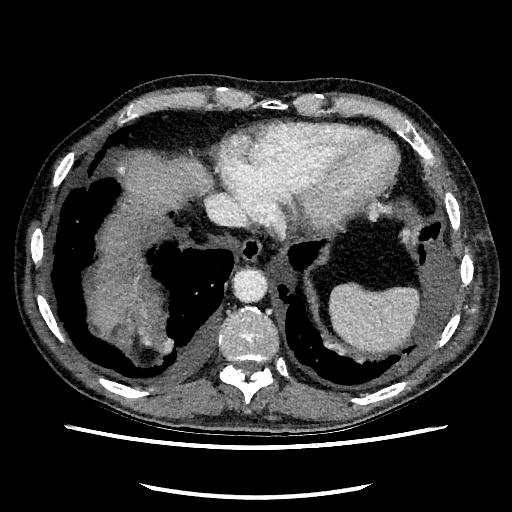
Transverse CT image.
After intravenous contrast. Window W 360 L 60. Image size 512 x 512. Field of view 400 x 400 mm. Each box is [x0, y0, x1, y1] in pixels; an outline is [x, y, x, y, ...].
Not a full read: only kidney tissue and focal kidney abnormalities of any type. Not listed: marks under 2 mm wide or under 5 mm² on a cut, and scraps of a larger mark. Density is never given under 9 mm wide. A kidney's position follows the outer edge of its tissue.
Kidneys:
This slice is about 4 cm above the level of the kidneys and shows no kidney.